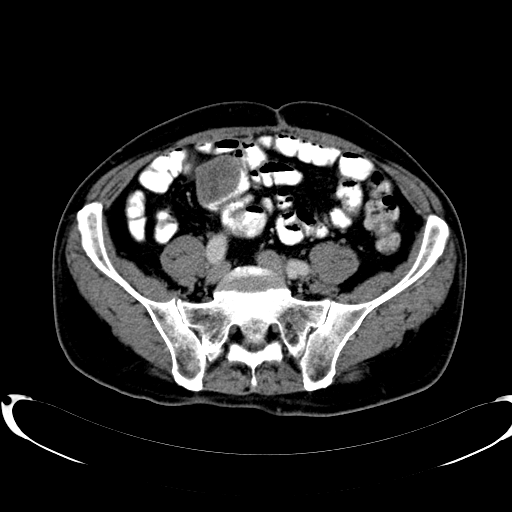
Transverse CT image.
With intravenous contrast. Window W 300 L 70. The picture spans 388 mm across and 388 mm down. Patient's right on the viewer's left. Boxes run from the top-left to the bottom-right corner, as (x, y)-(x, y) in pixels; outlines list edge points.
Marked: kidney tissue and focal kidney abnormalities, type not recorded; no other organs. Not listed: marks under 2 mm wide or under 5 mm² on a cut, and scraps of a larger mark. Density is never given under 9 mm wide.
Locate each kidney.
This slice is roughly 5 cm below the level of the kidneys and shows no kidney.
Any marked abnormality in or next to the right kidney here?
No.
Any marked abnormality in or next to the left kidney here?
No.